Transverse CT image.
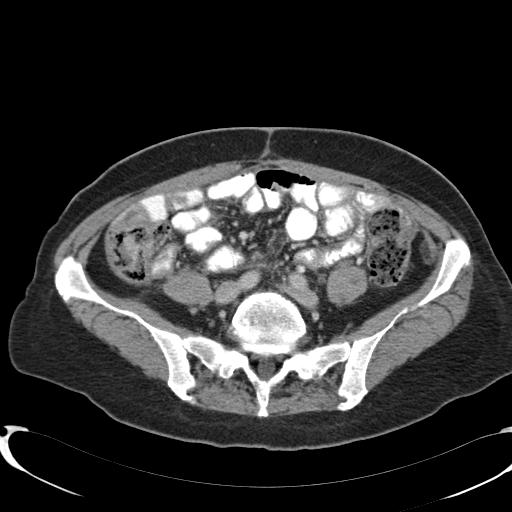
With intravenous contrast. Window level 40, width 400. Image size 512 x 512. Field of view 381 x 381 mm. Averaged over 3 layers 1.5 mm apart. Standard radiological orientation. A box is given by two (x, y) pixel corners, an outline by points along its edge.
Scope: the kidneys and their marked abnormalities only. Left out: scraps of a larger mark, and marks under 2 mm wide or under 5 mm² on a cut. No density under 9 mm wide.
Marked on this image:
This slice is about 4 cm below the level of the kidneys and shows no kidney.